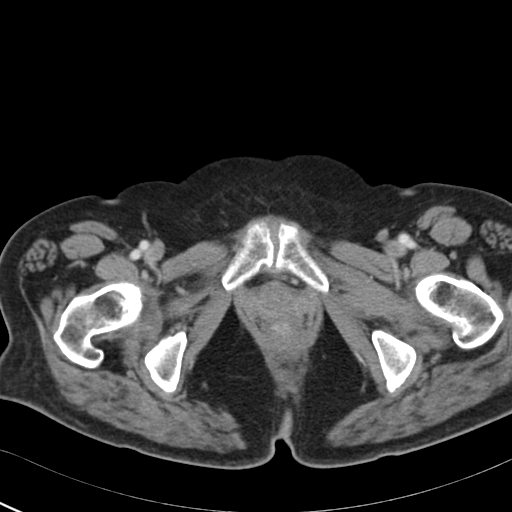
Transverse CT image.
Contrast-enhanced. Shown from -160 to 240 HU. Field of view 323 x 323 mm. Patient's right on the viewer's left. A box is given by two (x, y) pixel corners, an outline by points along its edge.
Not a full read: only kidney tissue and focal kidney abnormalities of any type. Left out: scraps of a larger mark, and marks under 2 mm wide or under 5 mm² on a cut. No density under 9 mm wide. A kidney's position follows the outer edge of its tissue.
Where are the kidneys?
No kidney is on this slice, which lies roughly 18 cm below the level of the kidneys.
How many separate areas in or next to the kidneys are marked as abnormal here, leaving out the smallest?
None.